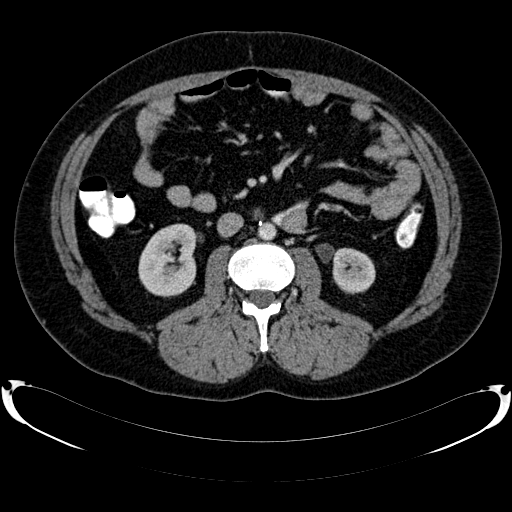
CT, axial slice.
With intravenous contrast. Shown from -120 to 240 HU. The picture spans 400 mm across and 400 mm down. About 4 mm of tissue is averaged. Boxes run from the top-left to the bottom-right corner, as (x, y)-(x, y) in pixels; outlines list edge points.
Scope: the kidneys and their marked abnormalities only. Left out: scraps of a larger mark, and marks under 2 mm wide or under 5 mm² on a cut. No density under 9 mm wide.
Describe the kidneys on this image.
Right kidney tissue: outline (174, 224) (186, 224) (190, 226) (189, 227) (192, 228) (196, 234) (196, 246) (192, 254) (193, 259) (195, 260) (195, 278) (193, 279) (192, 284) (186, 291) (174, 294) (173, 296) (160, 296) (159, 294) (155, 294) (148, 291) (146, 286) (142, 283) (140, 278) (140, 260) (142, 252) (145, 249) (147, 243) (150, 241) (150, 239) (161, 229) (167, 228) (168, 226). Left kidney tissue: outline (339, 248) (352, 248) (353, 250) (365, 253) (374, 264) (375, 280) (371, 287) (367, 289) (365, 292) (349, 293) (343, 291) (335, 283) (334, 253), cut through its lower pole.
No focal abnormality is marked in either kidney on this image.